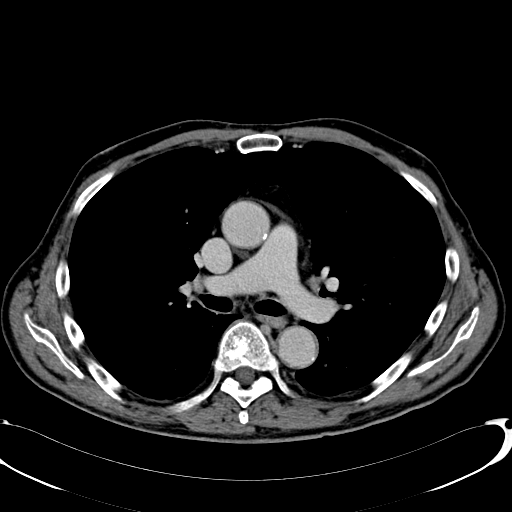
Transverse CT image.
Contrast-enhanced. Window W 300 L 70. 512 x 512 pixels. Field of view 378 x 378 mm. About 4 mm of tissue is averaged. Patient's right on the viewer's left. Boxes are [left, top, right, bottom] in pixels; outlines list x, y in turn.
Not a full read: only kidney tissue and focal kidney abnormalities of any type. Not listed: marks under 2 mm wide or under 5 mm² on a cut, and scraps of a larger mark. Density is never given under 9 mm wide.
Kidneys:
No kidney is on this slice, which lies about 18 cm above the level of the kidneys.